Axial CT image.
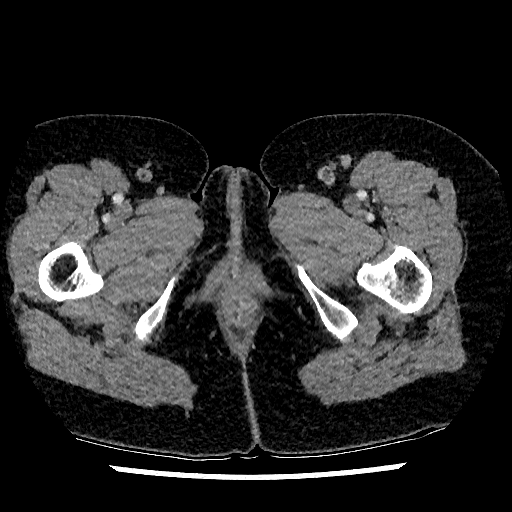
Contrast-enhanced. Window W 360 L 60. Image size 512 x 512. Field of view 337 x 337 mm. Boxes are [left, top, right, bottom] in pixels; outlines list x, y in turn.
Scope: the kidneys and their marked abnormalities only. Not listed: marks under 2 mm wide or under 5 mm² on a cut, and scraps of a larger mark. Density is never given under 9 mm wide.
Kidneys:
The slice lies below the level of the kidneys, by roughly 24 cm; no kidney tissue is cut.